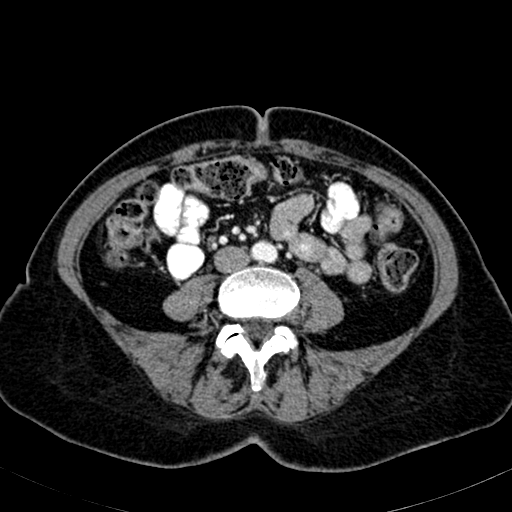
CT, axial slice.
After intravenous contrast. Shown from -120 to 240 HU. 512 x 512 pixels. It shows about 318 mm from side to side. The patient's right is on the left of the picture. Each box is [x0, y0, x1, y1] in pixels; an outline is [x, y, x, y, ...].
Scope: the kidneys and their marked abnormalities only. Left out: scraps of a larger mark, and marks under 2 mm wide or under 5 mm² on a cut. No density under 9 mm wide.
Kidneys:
This slice is about 4 cm below the level of the kidneys and shows no kidney.